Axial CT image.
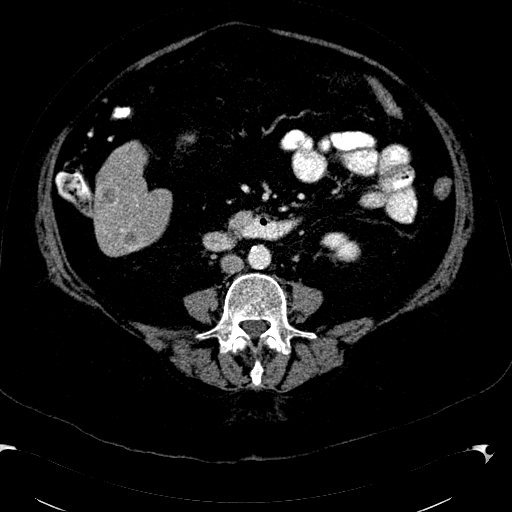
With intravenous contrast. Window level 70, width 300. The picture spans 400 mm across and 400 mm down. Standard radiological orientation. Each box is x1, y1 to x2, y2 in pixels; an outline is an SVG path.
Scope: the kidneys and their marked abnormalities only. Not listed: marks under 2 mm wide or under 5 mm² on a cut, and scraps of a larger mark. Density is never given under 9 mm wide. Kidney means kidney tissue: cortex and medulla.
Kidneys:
The right kidney is not seen on this cut. The left renal parenchyma is at x1=322 y1=231 x2=360 y2=262, at the level of its lower pole.
The left kidney shows no marked focal lesion here.